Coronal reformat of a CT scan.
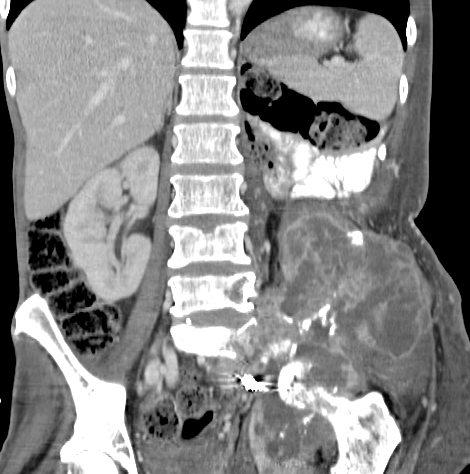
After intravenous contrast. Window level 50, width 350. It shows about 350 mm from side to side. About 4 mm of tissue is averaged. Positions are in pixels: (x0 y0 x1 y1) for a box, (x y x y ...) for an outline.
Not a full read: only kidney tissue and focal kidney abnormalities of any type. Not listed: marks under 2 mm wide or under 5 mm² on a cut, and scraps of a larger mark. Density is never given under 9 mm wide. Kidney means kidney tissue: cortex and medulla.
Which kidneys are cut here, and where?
Right kidney tissue: (61 145 162 303). There is no left kidney.
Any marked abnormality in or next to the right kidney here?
No. No abnormality is recorded in the right kidney on this cut.
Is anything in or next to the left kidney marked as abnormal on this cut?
No.